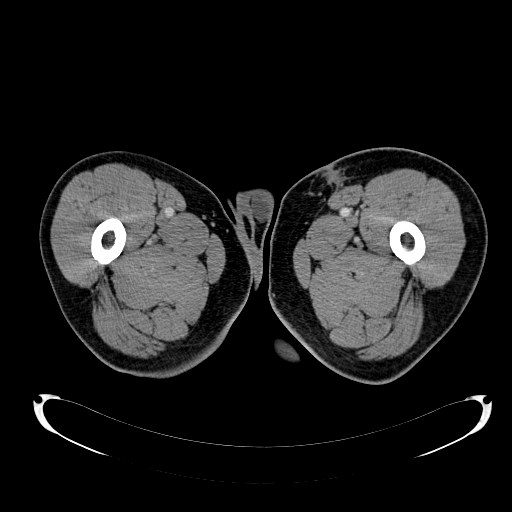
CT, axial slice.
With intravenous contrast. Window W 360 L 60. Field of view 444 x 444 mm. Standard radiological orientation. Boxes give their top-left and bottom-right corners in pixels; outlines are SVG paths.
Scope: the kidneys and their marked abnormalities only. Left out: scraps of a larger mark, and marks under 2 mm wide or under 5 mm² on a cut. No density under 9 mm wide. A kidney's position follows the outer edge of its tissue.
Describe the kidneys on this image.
This slice is roughly 29 cm below the level of the kidneys and shows no kidney.